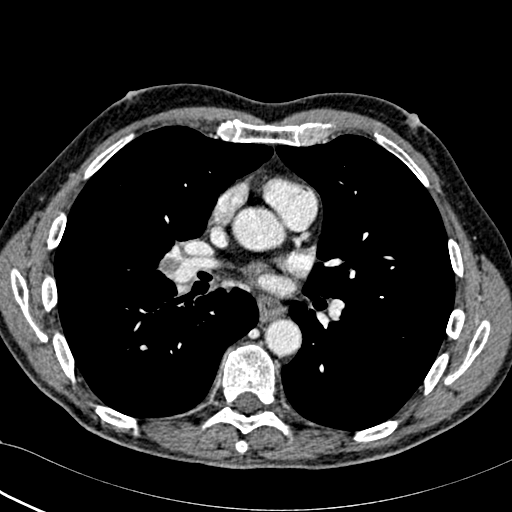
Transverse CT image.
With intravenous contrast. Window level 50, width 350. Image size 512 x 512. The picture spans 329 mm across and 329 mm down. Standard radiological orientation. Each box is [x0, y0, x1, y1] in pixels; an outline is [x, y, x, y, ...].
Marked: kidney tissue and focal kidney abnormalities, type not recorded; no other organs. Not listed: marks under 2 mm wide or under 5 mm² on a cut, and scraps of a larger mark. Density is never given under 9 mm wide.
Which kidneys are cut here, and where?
The slice lies above the level of the kidney, by roughly 13 cm; no kidney tissue is cut.
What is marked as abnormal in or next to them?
None.